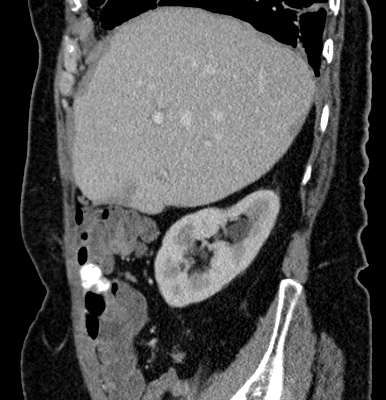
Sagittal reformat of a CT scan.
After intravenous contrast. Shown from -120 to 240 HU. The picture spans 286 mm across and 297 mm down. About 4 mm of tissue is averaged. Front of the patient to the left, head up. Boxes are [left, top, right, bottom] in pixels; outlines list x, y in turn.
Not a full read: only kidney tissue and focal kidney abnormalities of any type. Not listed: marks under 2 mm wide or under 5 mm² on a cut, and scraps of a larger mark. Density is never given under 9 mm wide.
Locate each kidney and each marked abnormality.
Right kidney tissue: [153, 188, 282, 309].
No focal abnormality is marked in the right kidney on this image.